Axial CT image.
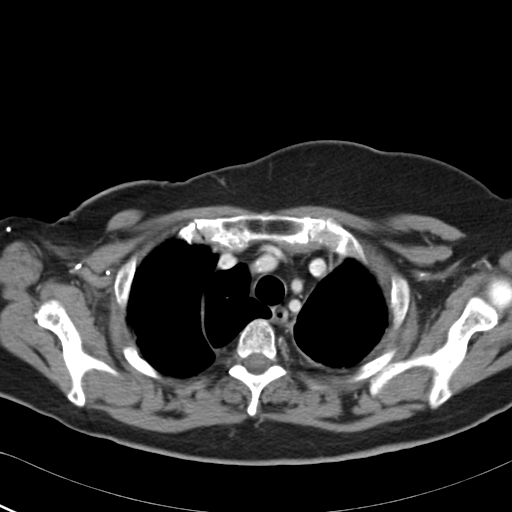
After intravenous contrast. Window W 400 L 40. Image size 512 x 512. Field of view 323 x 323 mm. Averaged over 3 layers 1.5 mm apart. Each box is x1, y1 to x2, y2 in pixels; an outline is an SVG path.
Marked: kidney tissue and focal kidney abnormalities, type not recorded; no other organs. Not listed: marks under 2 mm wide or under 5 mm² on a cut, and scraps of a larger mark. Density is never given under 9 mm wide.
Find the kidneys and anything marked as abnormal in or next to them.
The slice lies above the level of the kidneys, by about 22 cm; no kidney tissue is cut.